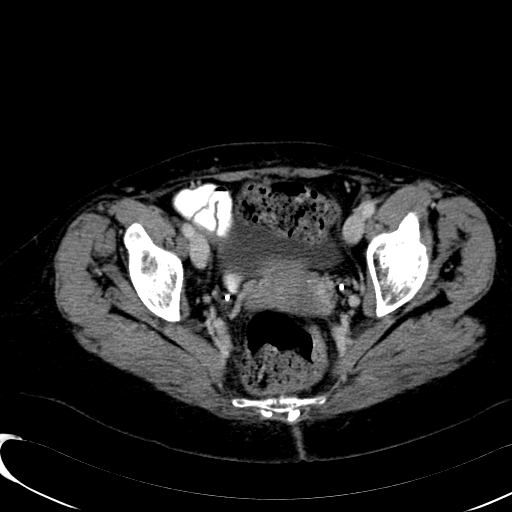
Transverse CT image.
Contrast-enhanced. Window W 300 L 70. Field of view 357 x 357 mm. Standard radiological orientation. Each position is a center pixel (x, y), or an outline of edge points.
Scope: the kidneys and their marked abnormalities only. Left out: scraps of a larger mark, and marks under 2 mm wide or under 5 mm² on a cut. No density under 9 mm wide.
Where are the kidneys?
No kidney is on this slice, which lies roughly 14 cm below the level of the kidneys.
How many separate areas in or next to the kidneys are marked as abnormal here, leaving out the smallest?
None.